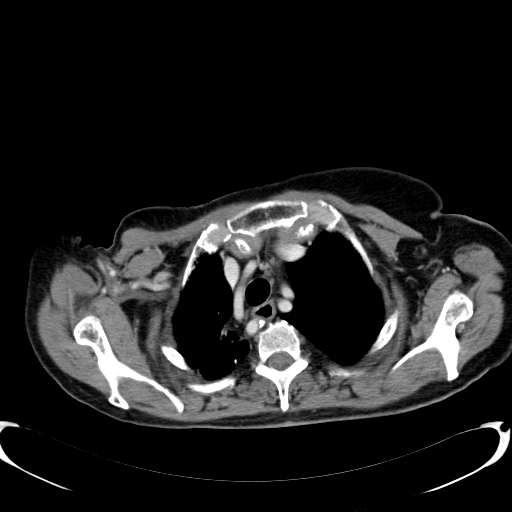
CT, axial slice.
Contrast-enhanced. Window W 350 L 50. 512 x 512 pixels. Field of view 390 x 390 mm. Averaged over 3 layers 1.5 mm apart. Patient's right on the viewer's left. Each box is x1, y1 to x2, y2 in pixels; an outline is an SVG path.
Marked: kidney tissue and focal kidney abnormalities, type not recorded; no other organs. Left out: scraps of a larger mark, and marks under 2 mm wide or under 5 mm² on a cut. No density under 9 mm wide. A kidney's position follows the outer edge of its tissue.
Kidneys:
No kidney is on this slice, which lies roughly 24 cm above the level of the kidney.